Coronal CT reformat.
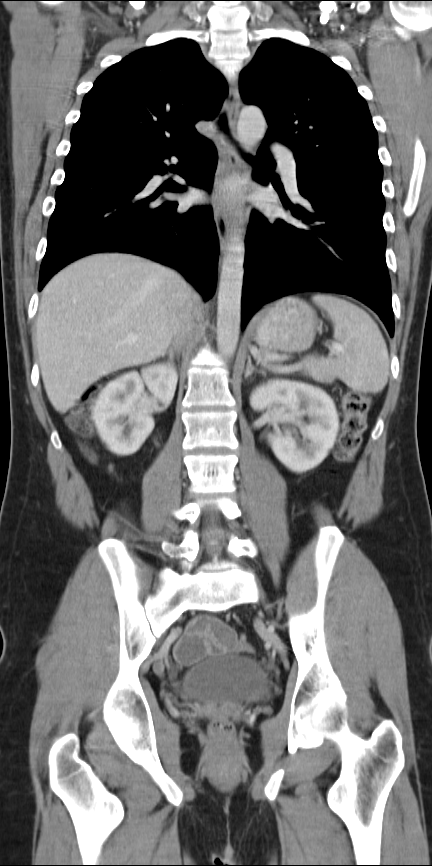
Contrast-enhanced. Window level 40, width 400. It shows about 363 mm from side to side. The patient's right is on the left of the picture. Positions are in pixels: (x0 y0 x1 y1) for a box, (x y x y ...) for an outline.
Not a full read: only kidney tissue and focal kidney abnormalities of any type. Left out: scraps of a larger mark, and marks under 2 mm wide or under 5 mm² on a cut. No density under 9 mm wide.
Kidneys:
Right kidney tissue: outline (154 365 166 365 175 371 177 370 178 378 176 389 171 401 167 405 161 406 153 412 153 430 140 448 135 453 126 457 118 456 110 451 107 446 103 443 93 420 93 405 103 388 116 378 125 373 132 371 139 372). Left kidney tissue: outline (276 380 300 382 304 384 310 384 319 388 333 400 339 416 338 435 327 457 316 468 304 473 296 473 291 471 277 458 270 446 269 436 276 432 290 433 299 443 302 439 302 424 307 424 309 422 308 419 306 417 304 417 300 421 298 418 294 418 295 415 289 409 282 405 275 405 267 412 257 412 253 409 251 405 251 397 258 388).
No focal abnormality is marked in either kidney on this image.